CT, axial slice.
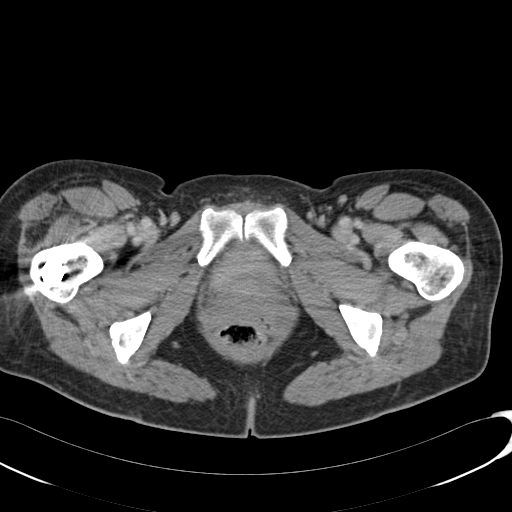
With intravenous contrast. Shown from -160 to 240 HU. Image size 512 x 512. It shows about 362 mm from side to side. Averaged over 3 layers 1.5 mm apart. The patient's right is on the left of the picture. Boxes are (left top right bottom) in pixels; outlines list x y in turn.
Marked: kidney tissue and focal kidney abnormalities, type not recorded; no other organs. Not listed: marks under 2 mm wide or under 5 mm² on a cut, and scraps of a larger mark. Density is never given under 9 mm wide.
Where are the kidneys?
The slice lies below the level of the kidneys, by roughly 22 cm; no kidney tissue is cut.
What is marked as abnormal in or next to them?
None.